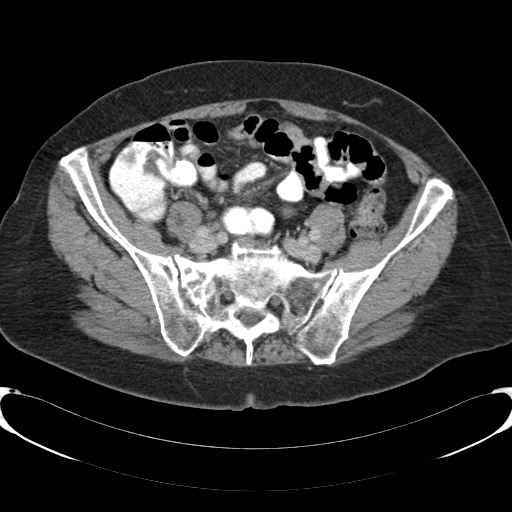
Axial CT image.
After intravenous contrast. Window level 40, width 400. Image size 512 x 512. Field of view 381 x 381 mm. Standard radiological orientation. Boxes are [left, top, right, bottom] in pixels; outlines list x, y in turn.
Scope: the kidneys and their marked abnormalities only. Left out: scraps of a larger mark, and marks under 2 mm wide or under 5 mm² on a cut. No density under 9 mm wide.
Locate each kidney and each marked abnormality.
The slice lies below the level of the kidneys, by about 4 cm; no kidney tissue is cut.